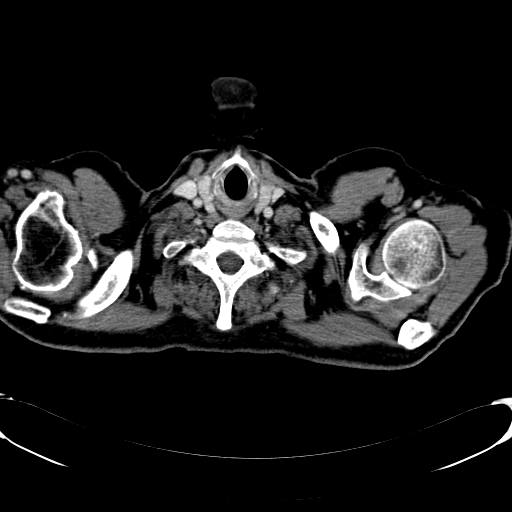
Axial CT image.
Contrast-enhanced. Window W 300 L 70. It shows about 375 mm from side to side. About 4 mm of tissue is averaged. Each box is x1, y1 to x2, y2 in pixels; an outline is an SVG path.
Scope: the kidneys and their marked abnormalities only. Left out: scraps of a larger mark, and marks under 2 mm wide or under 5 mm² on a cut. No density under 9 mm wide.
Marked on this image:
No kidney is on this slice, which lies roughly 28 cm above the level of the kidneys.